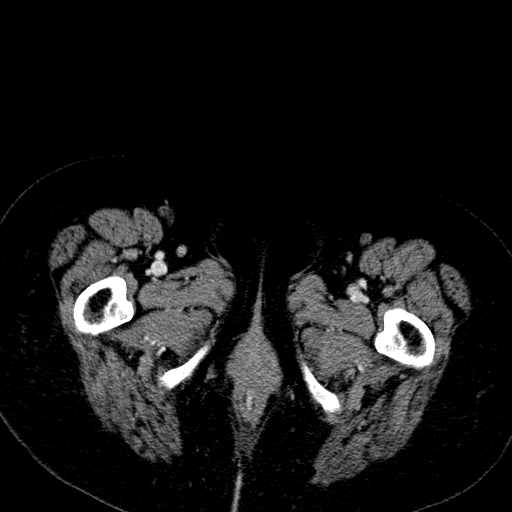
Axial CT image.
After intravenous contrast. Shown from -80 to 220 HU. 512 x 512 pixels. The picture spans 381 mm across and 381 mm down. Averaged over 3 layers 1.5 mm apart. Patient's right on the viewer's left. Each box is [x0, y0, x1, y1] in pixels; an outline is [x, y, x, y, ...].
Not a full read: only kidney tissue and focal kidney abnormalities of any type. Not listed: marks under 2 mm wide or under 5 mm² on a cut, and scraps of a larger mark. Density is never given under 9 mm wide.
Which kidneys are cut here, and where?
The slice lies below the level of the kidneys, by about 21 cm; no kidney tissue is cut.
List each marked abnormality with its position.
None.